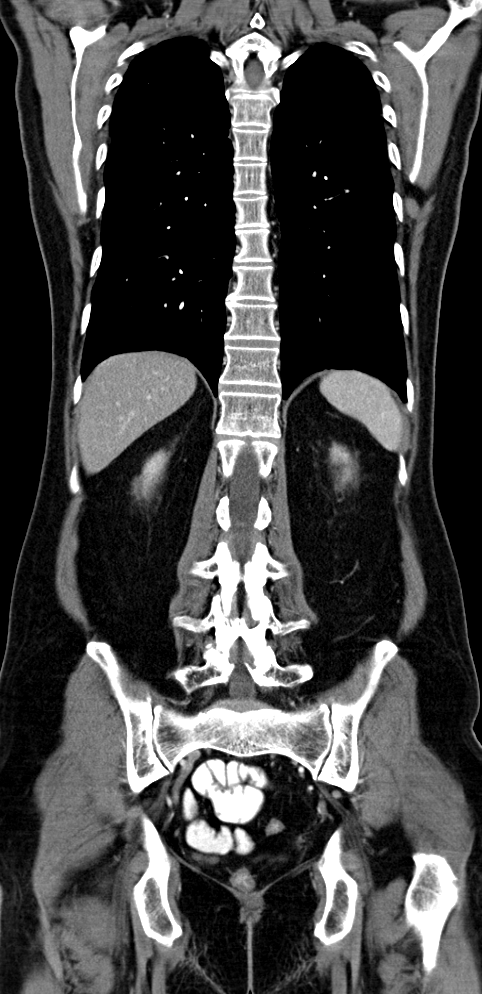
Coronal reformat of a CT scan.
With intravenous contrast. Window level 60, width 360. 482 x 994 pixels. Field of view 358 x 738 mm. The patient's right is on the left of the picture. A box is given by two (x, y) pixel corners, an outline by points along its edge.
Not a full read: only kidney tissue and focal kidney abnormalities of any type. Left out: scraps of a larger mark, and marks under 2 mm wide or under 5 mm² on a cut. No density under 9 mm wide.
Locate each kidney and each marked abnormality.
Right kidney tissue: (142, 451)-(167, 493). Left kidney (330, 442)-(356, 486).
No focal abnormality is marked in either kidney on this image.